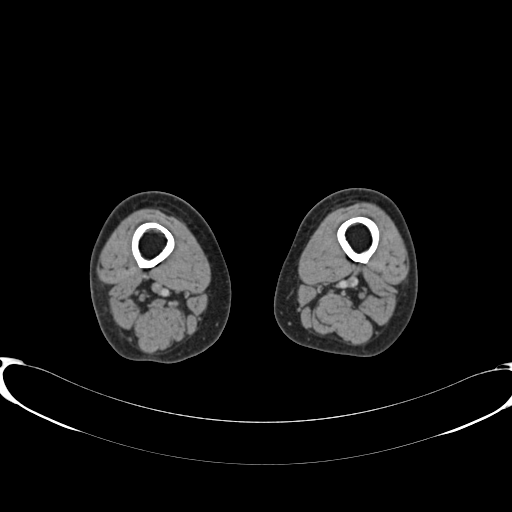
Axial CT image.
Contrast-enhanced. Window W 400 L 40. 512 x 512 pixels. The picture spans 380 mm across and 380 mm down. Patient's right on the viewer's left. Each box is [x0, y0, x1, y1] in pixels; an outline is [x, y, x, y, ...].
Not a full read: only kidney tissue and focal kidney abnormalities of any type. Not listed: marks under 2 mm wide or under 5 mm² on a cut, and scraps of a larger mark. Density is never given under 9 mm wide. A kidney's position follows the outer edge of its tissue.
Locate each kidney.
No kidney is on this slice, which lies about 45 cm below the level of the kidneys.
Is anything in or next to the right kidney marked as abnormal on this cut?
No.
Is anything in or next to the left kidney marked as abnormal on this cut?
No.